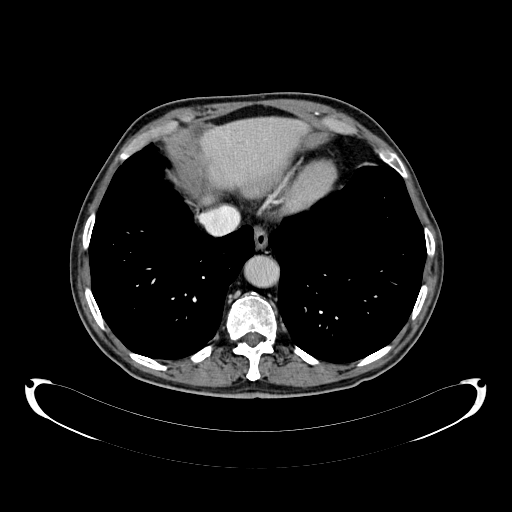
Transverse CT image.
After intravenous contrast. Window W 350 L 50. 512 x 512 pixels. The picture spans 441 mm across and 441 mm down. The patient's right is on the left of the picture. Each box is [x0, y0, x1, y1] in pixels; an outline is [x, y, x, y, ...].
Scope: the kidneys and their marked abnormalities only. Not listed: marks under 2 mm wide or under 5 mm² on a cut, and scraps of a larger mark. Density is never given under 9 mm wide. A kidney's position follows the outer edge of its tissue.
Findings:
No kidney is on this slice, which lies about 4 cm above the level of the kidneys.